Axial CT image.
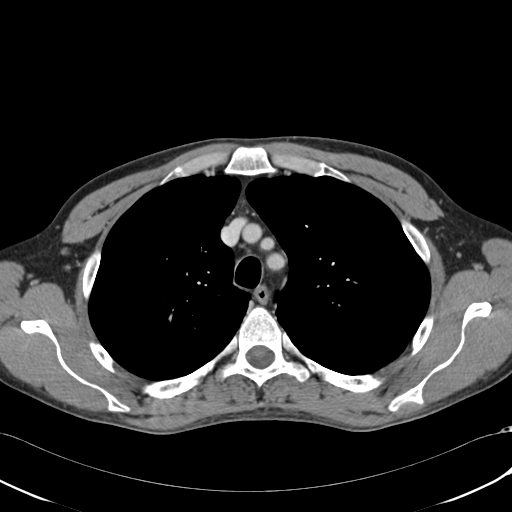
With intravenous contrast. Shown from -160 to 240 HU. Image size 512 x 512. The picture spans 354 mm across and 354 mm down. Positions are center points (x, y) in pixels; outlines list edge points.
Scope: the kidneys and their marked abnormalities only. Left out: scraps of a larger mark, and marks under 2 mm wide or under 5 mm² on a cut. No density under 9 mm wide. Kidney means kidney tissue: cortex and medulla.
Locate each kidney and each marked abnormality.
The slice lies above the level of the kidneys, by roughly 23 cm; no kidney tissue is cut.